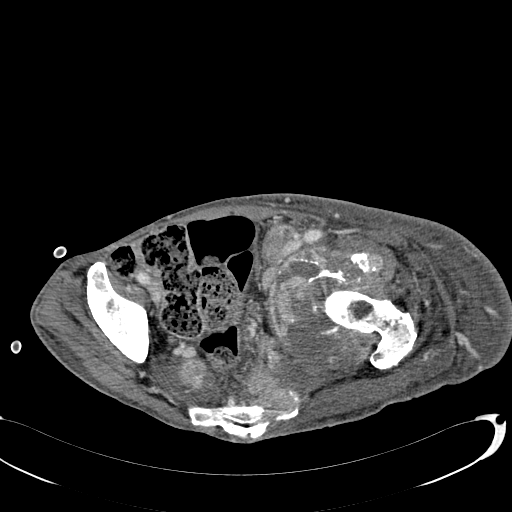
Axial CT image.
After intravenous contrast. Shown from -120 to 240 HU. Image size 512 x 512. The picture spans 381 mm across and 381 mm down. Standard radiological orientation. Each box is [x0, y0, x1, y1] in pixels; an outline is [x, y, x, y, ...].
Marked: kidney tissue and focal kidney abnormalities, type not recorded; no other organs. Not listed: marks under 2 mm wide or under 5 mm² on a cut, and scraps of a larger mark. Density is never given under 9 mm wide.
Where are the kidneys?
No kidney is on this slice, which lies roughly 9 cm below the level of the kidney.
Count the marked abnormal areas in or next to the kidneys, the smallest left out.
None.